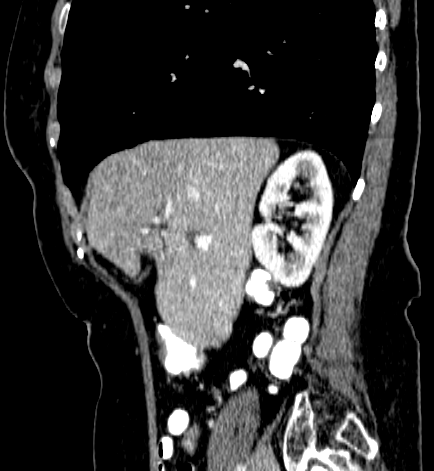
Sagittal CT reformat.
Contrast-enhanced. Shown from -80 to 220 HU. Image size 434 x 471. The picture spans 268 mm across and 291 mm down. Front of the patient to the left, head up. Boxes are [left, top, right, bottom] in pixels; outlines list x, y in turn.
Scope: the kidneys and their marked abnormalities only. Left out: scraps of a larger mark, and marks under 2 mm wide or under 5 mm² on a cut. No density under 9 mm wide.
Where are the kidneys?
The right renal parenchyma is at [251, 149, 335, 289].
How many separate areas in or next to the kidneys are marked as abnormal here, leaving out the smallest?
None.
No abnormality is recorded in the right kidney on this cut.